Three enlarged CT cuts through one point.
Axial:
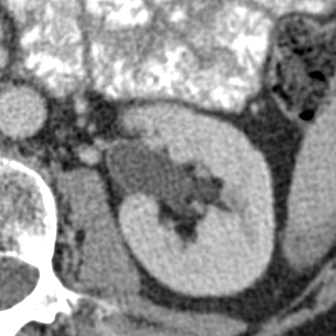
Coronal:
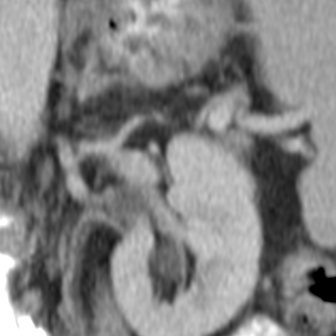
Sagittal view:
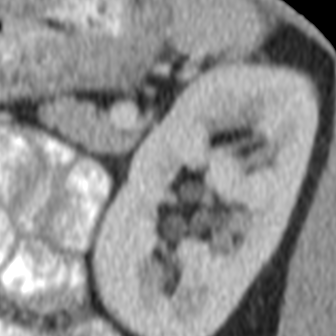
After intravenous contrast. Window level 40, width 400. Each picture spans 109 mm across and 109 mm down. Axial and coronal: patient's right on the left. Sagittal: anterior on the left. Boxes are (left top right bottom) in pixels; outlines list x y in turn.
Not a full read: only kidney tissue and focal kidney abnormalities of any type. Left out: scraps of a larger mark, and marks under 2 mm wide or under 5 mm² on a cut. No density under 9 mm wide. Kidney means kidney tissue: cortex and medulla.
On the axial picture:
Left kidney tissue: outline (145 109 181 109 197 117 206 117 208 119 222 121 236 128 264 160 266 170 268 172 270 171 270 187 273 193 273 210 275 212 275 239 270 250 270 255 266 261 266 266 256 278 253 285 241 287 227 294 218 296 190 296 184 294 165 281 154 277 126 240 119 216 119 205 122 200 134 196 139 192 149 192 155 198 158 207 158 218 164 230 166 232 172 232 176 234 180 240 189 243 198 237 198 227 196 225 204 214 205 206 212 202 222 202 224 199 225 184 220 179 214 177 206 175 199 177 194 172 194 166 197 163 195 160 185 161 173 157 171 155 172 151 169 149 170 146 166 140 160 138 162 135 162 130 158 128 128 129 126 115 130 111 143 111); the slice crosses its interpolar region.
No focal abnormality is marked in the left kidney on this image.
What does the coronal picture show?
Left kidney tissue: outline (181 135 202 138 216 149 231 155 241 164 248 175 251 181 252 199 256 205 255 211 261 227 260 262 257 266 257 277 246 301 228 323 224 327 214 330 207 335 138 335 117 299 113 272 115 252 124 236 136 225 145 222 153 237 148 254 148 274 152 283 150 293 158 304 174 304 176 298 194 283 198 275 197 256 192 247 182 238 181 233 186 228 181 218 172 211 168 196 173 183 170 159 173 140).
No focal abnormality is marked in the left kidney on this image.
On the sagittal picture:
Left kidney tissue: outline (230 67 266 67 295 72 303 75 310 85 315 99 317 128 302 183 296 192 296 201 288 220 284 224 281 239 273 247 272 253 267 257 266 262 249 283 247 289 240 297 237 306 230 312 212 335 137 335 131 330 122 326 120 318 106 304 99 286 95 272 95 263 100 232 103 229 103 218 123 192 130 177 132 163 142 144 150 135 151 131 163 122 172 110 177 99 195 84 224 68).
No focal abnormality is recorded in the left kidney on this cut.